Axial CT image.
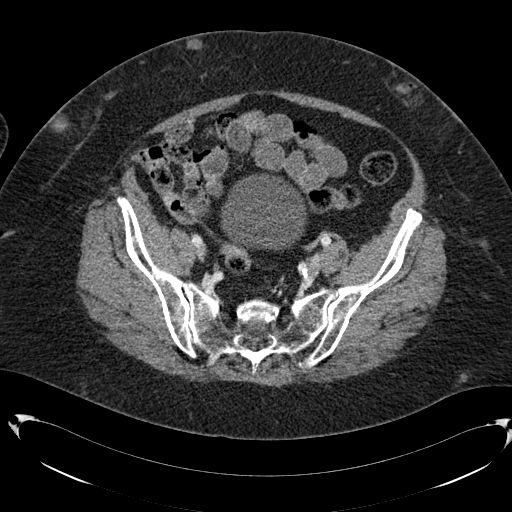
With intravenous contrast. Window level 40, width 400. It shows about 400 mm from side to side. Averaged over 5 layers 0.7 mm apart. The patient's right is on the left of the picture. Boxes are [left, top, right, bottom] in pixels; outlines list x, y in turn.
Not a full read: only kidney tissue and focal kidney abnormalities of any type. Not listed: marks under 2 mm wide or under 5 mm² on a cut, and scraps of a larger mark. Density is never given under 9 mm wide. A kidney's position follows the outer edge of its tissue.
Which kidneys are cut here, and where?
The slice lies below the level of the kidneys, by about 7 cm; no kidney tissue is cut.
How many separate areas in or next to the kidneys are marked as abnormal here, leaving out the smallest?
None.